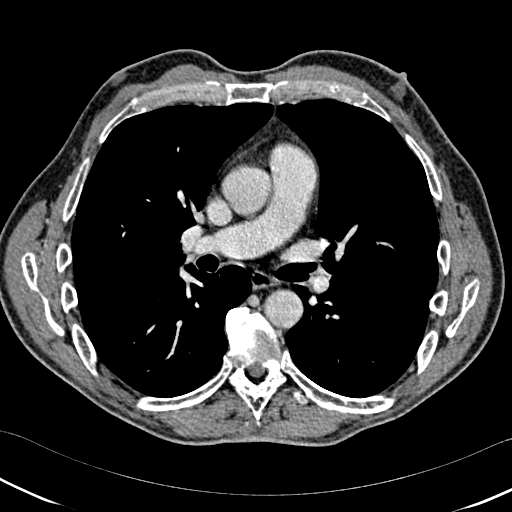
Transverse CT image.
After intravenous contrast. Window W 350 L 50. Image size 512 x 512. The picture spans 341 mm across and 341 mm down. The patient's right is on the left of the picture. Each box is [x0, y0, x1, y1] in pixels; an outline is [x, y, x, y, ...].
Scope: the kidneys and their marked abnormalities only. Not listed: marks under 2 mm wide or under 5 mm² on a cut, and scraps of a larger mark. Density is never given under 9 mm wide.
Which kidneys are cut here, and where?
This slice is roughly 13 cm above the level of the kidneys and shows no kidney.
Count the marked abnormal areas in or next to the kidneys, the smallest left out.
None.